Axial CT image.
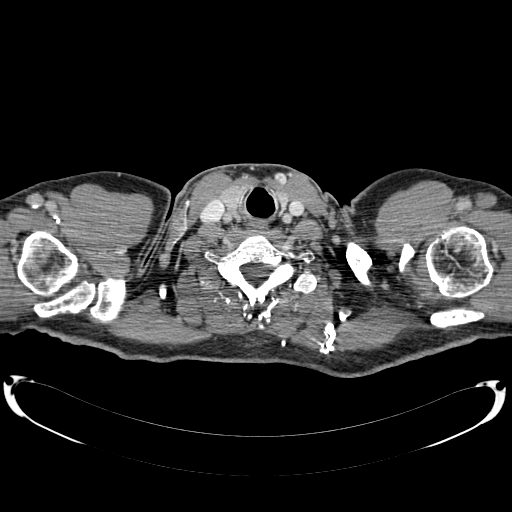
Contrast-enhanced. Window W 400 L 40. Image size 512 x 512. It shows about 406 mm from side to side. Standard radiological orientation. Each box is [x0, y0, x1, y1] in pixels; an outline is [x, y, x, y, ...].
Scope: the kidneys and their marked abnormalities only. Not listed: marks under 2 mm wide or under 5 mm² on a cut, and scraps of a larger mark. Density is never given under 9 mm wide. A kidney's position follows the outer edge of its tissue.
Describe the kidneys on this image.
No kidney is on this slice, which lies about 32 cm above the level of the kidneys.